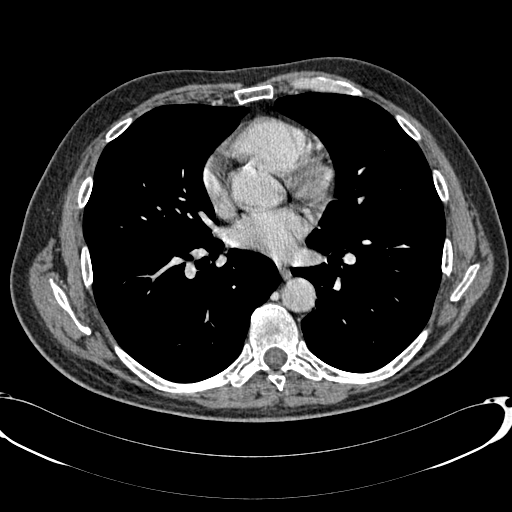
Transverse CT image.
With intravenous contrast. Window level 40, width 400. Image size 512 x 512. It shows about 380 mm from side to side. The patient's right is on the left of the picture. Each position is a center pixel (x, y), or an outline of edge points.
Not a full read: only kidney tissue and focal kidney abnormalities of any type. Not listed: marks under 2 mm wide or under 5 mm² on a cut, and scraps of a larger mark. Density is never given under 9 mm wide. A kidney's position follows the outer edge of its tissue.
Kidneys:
This slice is about 10 cm above the level of the kidneys and shows no kidney.